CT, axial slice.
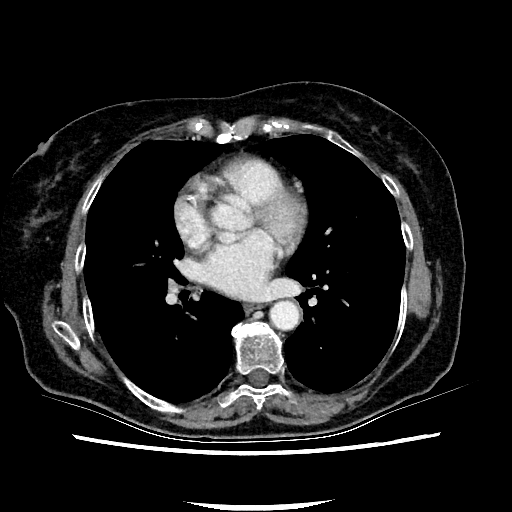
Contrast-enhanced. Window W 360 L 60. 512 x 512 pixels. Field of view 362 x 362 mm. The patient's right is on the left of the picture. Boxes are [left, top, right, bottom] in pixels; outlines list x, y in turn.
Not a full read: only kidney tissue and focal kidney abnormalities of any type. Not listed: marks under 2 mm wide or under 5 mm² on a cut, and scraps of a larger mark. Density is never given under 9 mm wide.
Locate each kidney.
The slice lies above the level of the kidneys, by about 12 cm; no kidney tissue is cut.
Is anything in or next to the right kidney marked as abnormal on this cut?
No.
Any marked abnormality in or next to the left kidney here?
No.